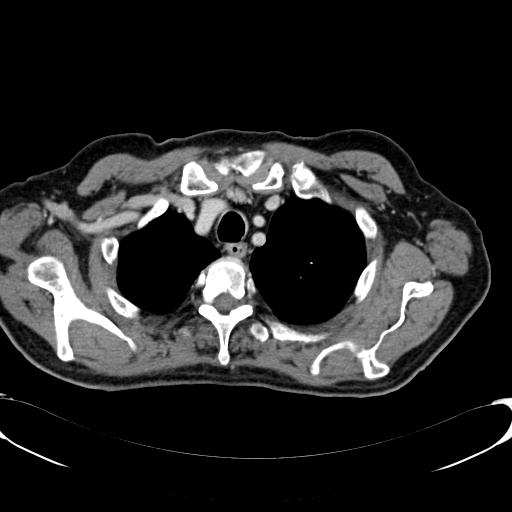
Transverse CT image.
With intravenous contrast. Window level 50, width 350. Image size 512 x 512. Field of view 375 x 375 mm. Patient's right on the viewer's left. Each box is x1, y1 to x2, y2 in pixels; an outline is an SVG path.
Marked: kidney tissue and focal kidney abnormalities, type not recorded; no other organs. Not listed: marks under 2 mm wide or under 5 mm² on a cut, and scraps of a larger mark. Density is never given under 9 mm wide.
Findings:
No kidney is on this slice, which lies roughly 24 cm above the level of the kidneys.